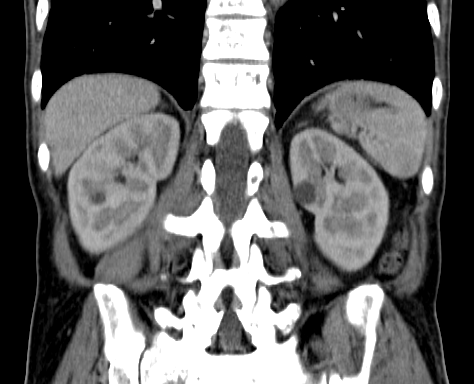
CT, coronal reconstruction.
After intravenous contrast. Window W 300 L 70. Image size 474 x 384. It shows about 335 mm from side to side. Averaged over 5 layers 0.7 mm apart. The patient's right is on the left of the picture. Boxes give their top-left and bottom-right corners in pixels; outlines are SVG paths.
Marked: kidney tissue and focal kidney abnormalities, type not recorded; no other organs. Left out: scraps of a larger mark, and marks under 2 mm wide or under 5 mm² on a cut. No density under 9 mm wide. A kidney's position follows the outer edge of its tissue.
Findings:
Right kidney tissue: outline M155 112H162L167 115H171L179 123L180 143L178 151L176 153L173 168L167 178L155 182L156 197L153 206L140 230L132 233L130 237L122 243L105 251L100 253L89 252L79 240L71 220L68 201V181L70 177V170L77 162L79 157L97 138L126 121L134 119L140 115Z. Left kidney tissue: outline M309 127L322 128L326 132L337 136L363 157L377 172L384 189L388 194V220L386 231L382 241L367 264L355 270L344 269L331 260L323 254L313 241L314 223L316 218L311 212L304 208V205L309 204L314 200V186L307 182H305L296 188L293 187L290 168V152L292 147V140L299 132H302Z.
| Finding and side | Description | Size on this cut | Attenuation | Position |
|---|---|---|---|---|
| focal abnormality, right kidney | lateral mid portion | 12 mm | attenuation near 20 HU, close to water in density, darker than the nearby kidney tissue (about 100 HU) | x1=88 y1=190 x2=107 y2=205 |
| focal abnormality, left kidney | medial part | 17 mm | about 10 HU inside, close to water in density | x1=291 y1=181 x2=316 y2=206 |